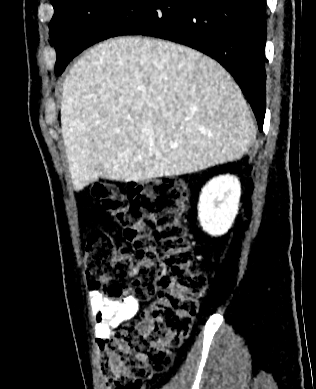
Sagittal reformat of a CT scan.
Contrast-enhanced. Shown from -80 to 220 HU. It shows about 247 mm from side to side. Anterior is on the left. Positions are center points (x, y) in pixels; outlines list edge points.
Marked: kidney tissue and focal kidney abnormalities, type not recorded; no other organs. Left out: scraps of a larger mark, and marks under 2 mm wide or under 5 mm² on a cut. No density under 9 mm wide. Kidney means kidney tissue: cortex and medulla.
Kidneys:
Right kidney tissue: outline (223, 176) (233, 176) (238, 179) (241, 199) (237, 215) (231, 226) (222, 234) (214, 235) (208, 233) (201, 227) (201, 217) (198, 215) (198, 206) (200, 199) (202, 197) (202, 191) (204, 187) (213, 179) (220, 178).
No focal abnormality is marked in the right kidney on this image.